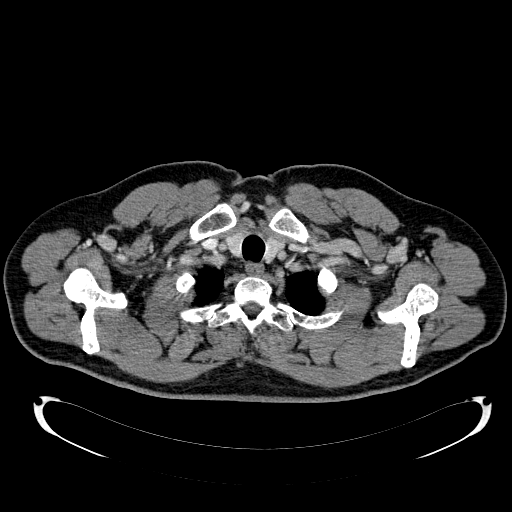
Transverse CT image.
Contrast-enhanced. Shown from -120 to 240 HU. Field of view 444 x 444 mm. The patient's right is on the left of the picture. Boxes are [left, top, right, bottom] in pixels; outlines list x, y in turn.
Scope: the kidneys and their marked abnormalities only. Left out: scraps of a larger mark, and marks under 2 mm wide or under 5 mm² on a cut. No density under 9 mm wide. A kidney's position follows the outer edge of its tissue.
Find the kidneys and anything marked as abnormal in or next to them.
The slice lies above the level of the kidneys, by about 28 cm; no kidney tissue is cut.